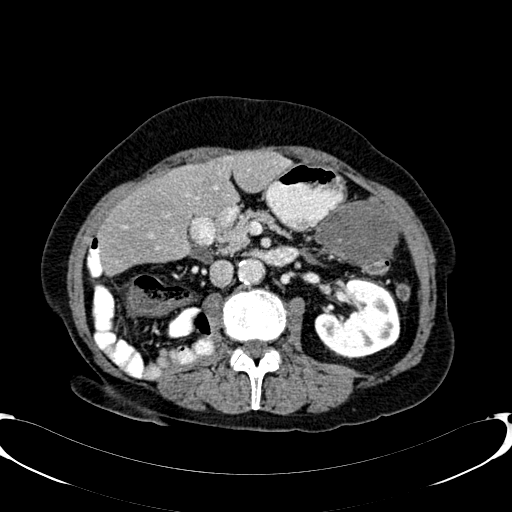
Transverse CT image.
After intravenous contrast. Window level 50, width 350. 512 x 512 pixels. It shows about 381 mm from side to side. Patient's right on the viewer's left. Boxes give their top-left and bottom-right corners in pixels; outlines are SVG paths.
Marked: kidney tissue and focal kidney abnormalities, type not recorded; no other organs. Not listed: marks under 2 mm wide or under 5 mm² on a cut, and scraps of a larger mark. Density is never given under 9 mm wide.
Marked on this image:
The right renal fossa holds no kidney. Left kidney tissue: x1=314 y1=278 x2=402 y2=359, cut through its middle third.
No focal abnormality is marked in the left kidney on this image.